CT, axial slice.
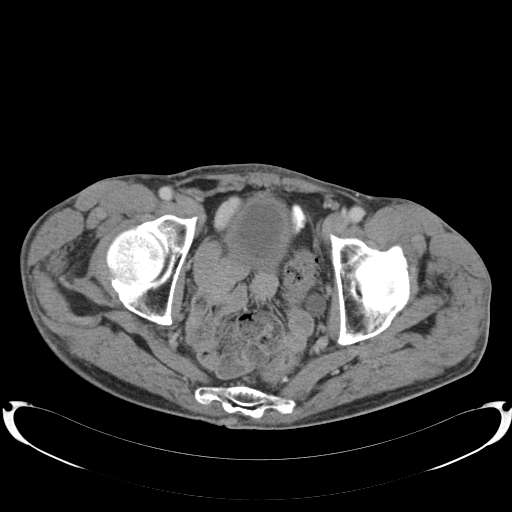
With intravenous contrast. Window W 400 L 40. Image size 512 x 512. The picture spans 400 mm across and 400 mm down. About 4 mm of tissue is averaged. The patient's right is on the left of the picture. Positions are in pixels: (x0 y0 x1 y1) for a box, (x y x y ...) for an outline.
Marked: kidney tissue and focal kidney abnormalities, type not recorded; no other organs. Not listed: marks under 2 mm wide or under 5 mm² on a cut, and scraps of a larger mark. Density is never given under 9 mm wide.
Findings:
The slice lies below the level of the kidneys, by about 12 cm; no kidney tissue is cut.